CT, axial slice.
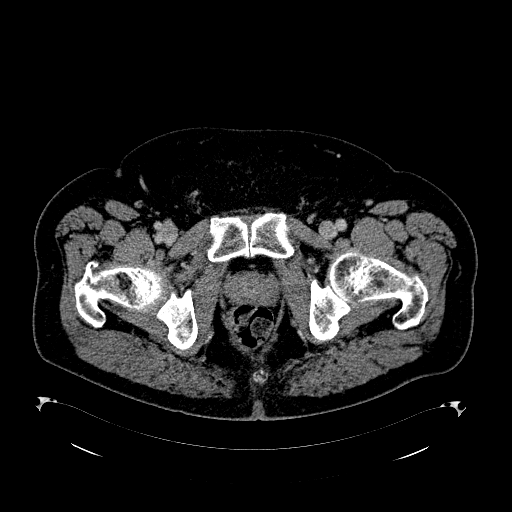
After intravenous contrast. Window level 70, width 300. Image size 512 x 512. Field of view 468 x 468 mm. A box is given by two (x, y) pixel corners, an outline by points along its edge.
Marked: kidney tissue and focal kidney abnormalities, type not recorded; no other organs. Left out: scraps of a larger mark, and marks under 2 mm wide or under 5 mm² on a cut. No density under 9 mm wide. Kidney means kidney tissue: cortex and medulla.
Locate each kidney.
No kidney is on this slice, which lies roughly 23 cm below the level of the kidneys.
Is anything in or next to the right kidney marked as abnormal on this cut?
No.
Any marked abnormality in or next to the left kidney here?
No.